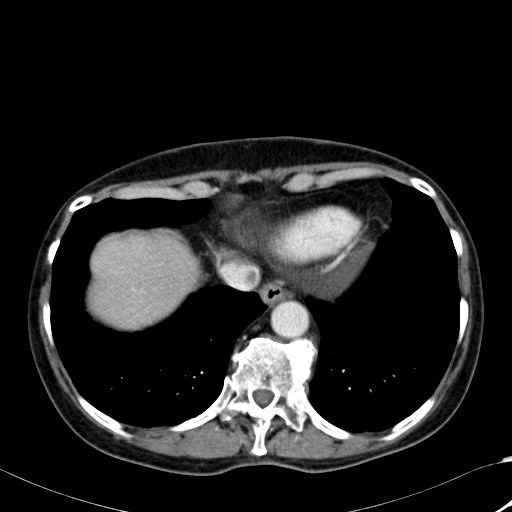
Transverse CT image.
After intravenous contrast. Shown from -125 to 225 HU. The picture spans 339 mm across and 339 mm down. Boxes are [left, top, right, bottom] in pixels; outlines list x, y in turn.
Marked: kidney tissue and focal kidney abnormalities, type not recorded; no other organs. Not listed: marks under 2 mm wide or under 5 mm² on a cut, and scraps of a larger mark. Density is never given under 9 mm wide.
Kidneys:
This slice is about 4 cm above the level of the kidney and shows no kidney.